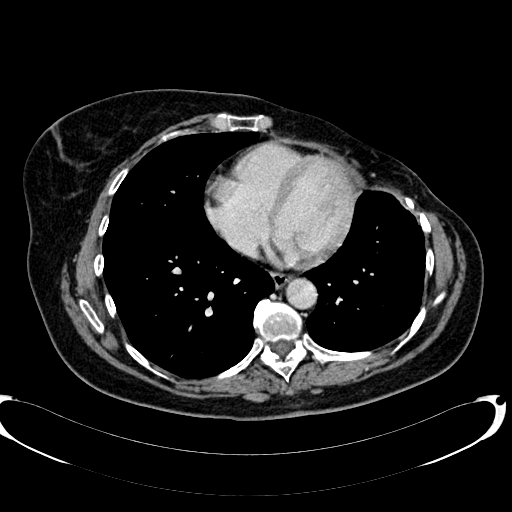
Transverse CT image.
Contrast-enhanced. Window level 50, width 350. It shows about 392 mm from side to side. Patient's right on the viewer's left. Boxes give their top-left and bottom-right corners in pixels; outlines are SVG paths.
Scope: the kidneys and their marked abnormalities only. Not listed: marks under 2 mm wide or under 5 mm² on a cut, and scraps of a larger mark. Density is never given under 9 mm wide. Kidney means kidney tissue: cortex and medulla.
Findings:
The slice lies above the level of the kidneys, by about 9 cm; no kidney tissue is cut.